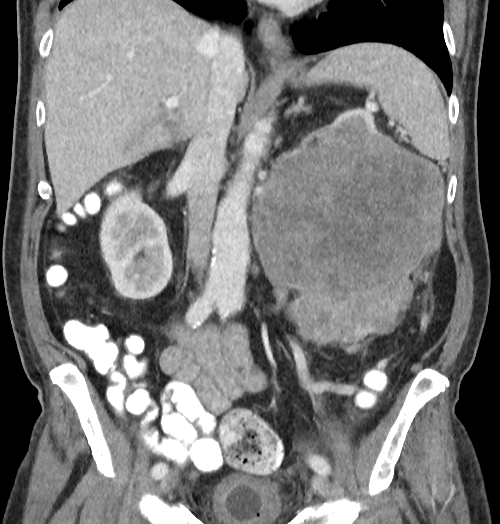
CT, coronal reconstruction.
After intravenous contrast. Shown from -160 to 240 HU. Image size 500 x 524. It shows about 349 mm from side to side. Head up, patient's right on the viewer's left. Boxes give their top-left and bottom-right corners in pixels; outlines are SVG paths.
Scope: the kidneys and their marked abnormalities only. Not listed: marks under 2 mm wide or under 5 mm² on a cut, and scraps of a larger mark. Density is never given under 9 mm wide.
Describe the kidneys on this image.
Right kidney tissue: x1=98 y1=190 x2=174 y2=303. Left kidney tissue: outline M359 108L363 109L365 112L374 117L377 127L382 132L381 134L361 132L355 129L336 128L328 131V134L323 138V145L314 146L310 149H297L318 127L332 122L338 115L350 109Z.
- 153 x 131 mm abnormality of the left kidney, outline M335 128L357 129L362 132L386 135L402 148L425 157L437 166L442 176L444 185V198L442 207V239L437 254L433 258L426 259L421 262L422 268L419 270L418 275H410L408 277L411 281L413 297L408 306L401 313L400 322L393 331L383 335H368L363 340L356 343L332 341L325 344H318L312 342L298 331L287 312L297 300L300 294L296 291H289L271 283L265 275L258 251L254 213L259 197L266 183L268 173L278 162L277 159L284 154L296 150L309 149L313 146L322 145L324 143V140L322 139L328 133V130Z; about 55 HU inside.